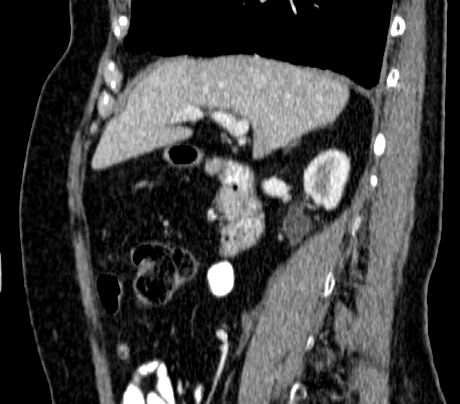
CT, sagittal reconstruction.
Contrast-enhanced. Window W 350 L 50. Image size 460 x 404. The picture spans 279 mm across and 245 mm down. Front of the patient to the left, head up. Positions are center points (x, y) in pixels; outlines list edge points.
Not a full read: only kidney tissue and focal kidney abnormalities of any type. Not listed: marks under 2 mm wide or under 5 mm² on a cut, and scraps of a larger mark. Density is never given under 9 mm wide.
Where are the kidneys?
Right kidney tissue: outline (325, 149) (340, 149) (348, 162) (349, 176) (339, 195) (338, 201) (333, 208) (326, 208) (324, 206) (318, 205) (305, 190) (305, 169).
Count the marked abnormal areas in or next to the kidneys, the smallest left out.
None.
No focal abnormality is marked in the right kidney on this image.